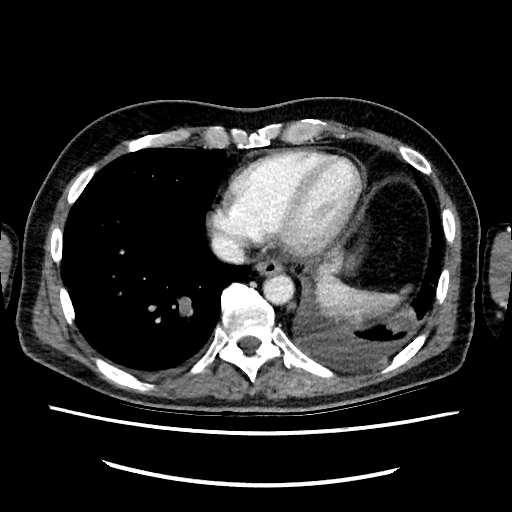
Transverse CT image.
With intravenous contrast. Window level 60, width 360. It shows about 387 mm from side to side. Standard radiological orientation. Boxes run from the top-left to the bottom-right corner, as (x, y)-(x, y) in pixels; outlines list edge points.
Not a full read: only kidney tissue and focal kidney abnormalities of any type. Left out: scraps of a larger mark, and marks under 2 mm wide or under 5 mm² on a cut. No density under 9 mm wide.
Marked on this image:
No kidney is on this slice, which lies roughly 7 cm above the level of the kidney.